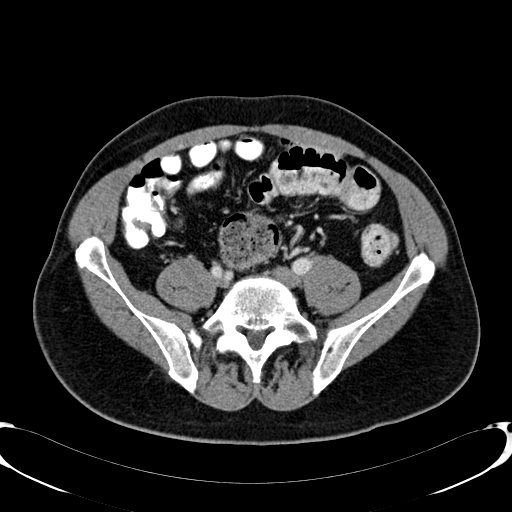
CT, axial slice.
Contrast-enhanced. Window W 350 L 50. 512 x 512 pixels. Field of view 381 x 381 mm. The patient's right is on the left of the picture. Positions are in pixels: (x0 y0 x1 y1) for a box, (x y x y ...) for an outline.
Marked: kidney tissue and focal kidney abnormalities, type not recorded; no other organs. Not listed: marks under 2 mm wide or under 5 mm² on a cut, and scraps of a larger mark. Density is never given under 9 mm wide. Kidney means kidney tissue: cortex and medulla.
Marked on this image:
No kidney is on this slice, which lies roughly 8 cm below the level of the kidneys.